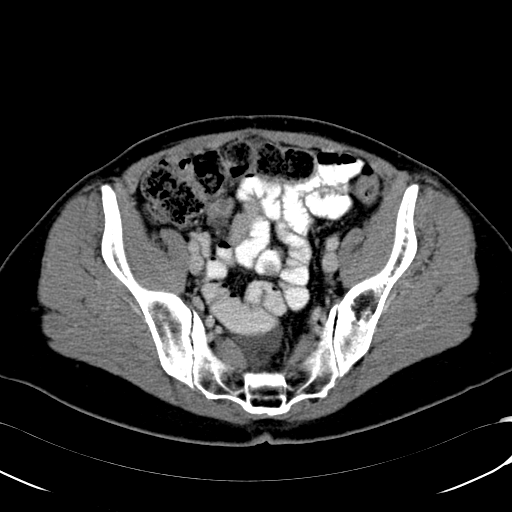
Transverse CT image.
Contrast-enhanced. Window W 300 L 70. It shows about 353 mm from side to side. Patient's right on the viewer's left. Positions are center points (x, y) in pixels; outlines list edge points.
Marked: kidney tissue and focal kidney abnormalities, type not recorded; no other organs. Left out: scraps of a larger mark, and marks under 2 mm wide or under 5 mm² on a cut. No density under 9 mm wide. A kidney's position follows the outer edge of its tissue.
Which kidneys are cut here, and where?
No kidney is on this slice, which lies about 10 cm below the level of the kidneys.
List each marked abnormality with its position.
None.